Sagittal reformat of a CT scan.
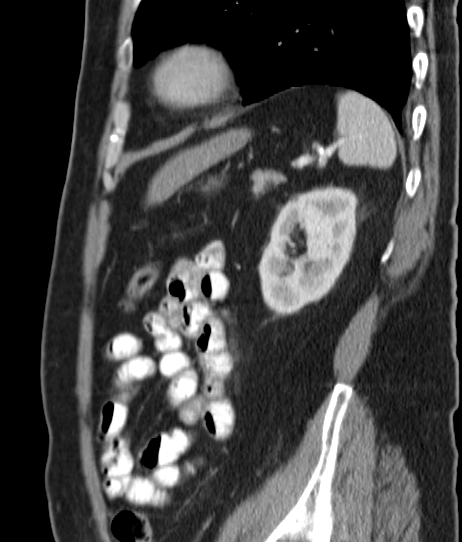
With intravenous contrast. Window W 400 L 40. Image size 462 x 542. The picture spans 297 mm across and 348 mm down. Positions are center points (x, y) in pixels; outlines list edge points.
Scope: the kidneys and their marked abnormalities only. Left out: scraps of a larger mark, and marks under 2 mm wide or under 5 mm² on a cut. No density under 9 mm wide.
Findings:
Left kidney tissue: outline (320, 189) (340, 189) (350, 193) (353, 192) (355, 194) (357, 199) (355, 239) (353, 241) (349, 256) (335, 280) (335, 284) (319, 301) (310, 303) (294, 313) (287, 315) (277, 315) (272, 311) (271, 308) (265, 302) (263, 297) (259, 272) (260, 261) (271, 243) (272, 230) (277, 218) (283, 212) (289, 202) (295, 202) (300, 196) (307, 192).
- The left kidney has a focal lesion of 6 by 5 mm, anterior part, at center (294, 198).